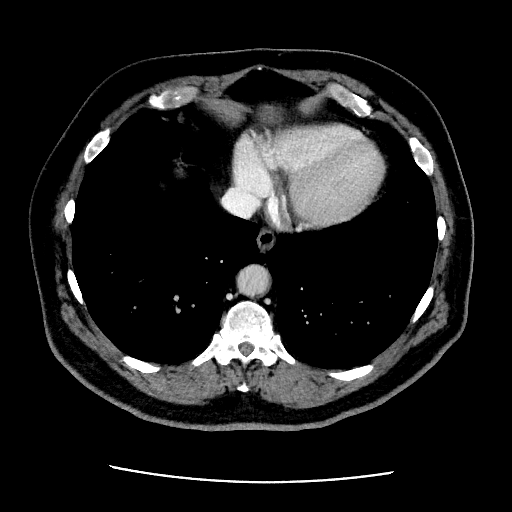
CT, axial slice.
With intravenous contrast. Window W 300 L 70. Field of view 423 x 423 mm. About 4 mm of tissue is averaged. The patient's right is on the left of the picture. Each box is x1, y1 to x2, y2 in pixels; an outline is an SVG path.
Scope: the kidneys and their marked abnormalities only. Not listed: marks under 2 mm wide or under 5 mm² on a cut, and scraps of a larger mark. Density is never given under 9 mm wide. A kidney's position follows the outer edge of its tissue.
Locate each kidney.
No kidney is on this slice, which lies roughly 6 cm above the level of the kidneys.
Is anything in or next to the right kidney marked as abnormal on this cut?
No.
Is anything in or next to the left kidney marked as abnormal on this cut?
No.